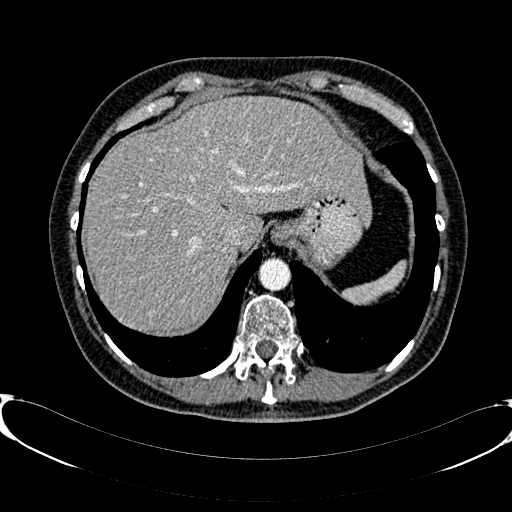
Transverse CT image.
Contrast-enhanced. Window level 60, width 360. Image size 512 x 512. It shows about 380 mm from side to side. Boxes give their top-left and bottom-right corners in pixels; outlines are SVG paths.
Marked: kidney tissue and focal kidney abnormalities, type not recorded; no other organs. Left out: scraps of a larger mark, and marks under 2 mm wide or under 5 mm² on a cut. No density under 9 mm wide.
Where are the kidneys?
No kidney is on this slice, which lies roughly 5 cm above the level of the kidneys.
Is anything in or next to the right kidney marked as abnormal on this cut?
No.
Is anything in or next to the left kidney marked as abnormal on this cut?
No.